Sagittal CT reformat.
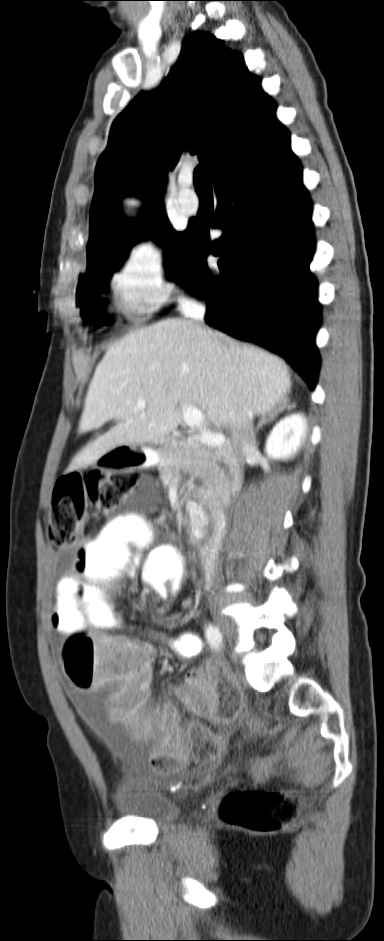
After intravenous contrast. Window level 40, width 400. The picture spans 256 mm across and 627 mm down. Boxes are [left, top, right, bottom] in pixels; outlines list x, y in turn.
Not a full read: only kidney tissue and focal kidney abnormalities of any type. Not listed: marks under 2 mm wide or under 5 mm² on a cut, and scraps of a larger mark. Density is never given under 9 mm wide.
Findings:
Right kidney [263, 411, 307, 463].
No abnormality is recorded in the right kidney on this cut.